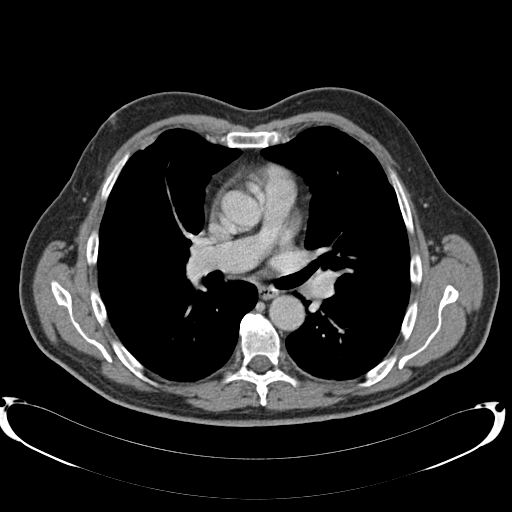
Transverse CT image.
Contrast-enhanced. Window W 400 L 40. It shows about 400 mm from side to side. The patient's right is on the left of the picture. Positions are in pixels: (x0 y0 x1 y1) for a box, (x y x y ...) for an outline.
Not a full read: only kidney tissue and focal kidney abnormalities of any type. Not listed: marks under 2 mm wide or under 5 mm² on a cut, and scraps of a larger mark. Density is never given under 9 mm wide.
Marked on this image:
This slice is about 12 cm above the level of the kidneys and shows no kidney.